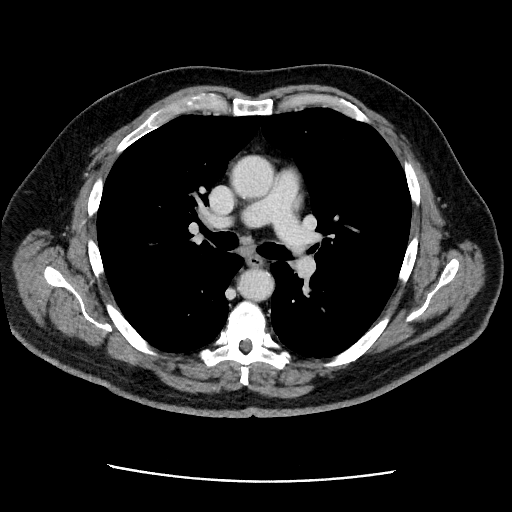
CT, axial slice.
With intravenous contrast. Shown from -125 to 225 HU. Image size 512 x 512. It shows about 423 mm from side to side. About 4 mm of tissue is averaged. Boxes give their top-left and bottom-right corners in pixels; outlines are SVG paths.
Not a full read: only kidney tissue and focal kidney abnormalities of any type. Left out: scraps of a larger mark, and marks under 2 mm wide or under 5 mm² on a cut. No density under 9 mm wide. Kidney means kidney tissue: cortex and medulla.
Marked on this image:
The slice lies above the level of the kidneys, by roughly 16 cm; no kidney tissue is cut.